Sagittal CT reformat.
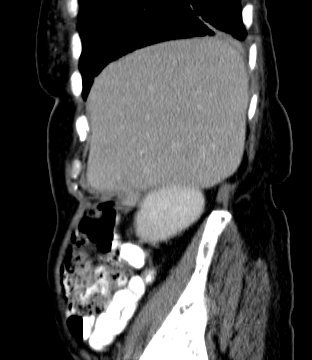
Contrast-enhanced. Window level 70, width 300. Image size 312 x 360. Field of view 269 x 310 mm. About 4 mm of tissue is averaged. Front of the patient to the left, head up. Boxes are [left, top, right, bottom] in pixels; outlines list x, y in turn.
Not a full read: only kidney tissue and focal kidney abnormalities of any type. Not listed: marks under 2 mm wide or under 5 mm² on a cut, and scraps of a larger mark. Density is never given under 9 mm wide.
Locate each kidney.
Right kidney [133, 182, 207, 246].
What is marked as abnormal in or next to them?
The right kidney shows no marked focal lesion here.